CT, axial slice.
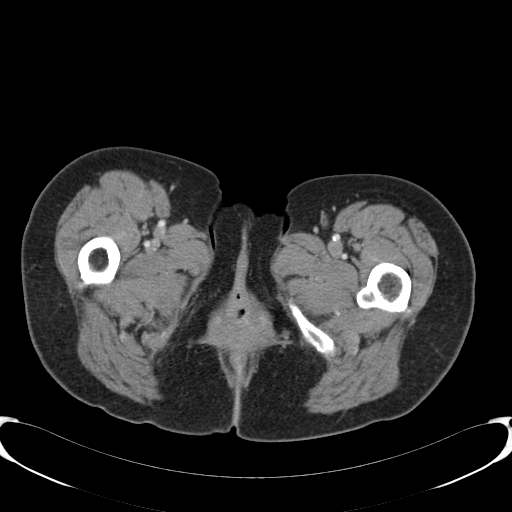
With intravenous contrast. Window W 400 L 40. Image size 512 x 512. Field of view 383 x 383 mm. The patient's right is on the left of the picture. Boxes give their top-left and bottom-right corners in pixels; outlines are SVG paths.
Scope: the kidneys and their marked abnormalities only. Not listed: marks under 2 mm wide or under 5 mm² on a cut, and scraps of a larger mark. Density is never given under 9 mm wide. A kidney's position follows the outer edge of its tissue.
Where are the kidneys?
The slice lies below the level of the kidneys, by roughly 22 cm; no kidney tissue is cut.
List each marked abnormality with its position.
None.